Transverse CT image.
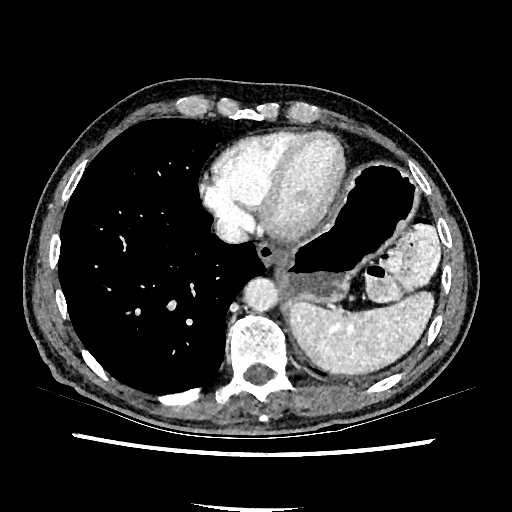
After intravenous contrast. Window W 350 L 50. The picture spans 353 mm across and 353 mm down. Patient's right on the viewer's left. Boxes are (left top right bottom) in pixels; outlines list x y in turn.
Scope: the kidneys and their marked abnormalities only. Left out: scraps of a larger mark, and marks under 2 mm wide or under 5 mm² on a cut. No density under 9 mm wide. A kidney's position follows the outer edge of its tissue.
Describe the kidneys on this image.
No kidney is on this slice, which lies roughly 3 cm above the level of the kidneys.